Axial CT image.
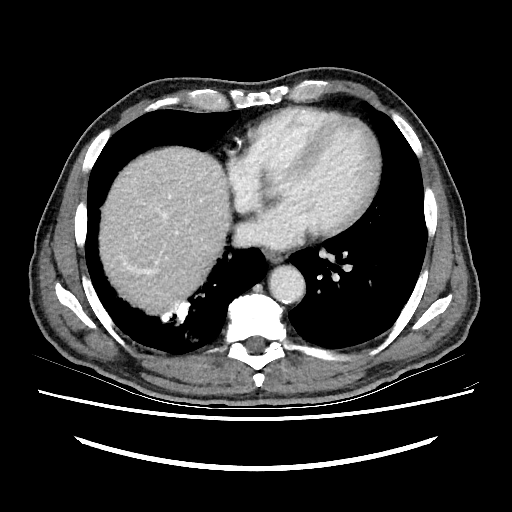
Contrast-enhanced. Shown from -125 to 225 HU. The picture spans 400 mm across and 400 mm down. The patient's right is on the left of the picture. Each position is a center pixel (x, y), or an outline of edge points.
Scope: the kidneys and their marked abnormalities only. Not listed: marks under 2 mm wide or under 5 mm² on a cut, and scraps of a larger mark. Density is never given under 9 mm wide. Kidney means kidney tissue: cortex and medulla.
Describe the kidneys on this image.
This slice is roughly 8 cm above the level of the kidneys and shows no kidney.